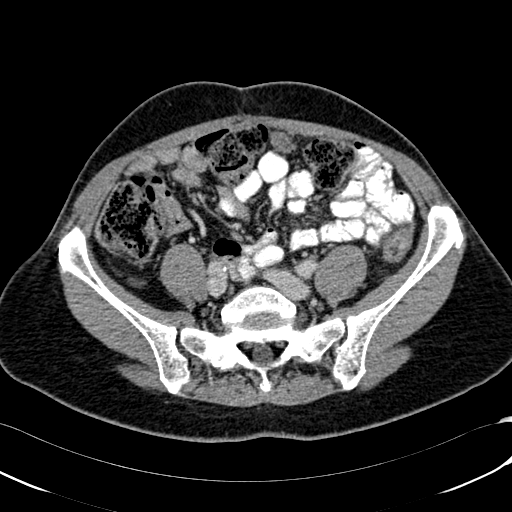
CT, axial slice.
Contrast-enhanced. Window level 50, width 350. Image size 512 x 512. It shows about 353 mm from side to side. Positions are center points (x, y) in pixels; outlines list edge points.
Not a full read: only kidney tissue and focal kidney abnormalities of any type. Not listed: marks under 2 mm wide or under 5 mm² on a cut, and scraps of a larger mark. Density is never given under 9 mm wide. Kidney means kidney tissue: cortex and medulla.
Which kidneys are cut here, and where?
The slice lies below the level of the kidneys, by about 5 cm; no kidney tissue is cut.
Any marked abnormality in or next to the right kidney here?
No.
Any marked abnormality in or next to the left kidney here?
No.